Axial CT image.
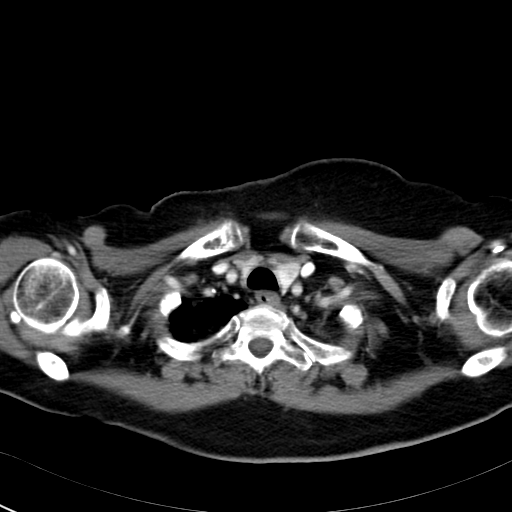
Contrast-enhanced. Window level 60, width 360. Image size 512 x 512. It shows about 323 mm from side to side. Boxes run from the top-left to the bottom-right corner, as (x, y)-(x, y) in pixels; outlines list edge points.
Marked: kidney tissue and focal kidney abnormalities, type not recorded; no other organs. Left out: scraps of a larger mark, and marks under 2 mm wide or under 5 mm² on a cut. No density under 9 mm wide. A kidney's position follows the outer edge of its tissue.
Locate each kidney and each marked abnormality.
No kidney is on this slice, which lies about 25 cm above the level of the kidneys.